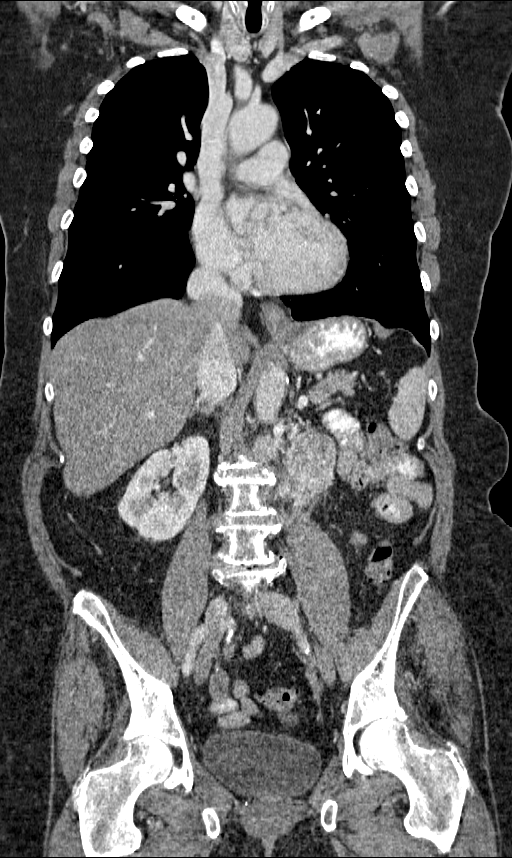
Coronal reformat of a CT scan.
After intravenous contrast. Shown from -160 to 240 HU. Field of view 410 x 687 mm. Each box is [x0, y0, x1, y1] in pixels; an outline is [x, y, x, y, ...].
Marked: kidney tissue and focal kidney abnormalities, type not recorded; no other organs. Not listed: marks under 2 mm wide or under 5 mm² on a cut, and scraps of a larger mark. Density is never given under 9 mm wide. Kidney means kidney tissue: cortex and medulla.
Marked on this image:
Right kidney tissue: [117, 435, 212, 540]. The left kidney is absent.
No focal lesion is recorded in the right kidney on this cut.